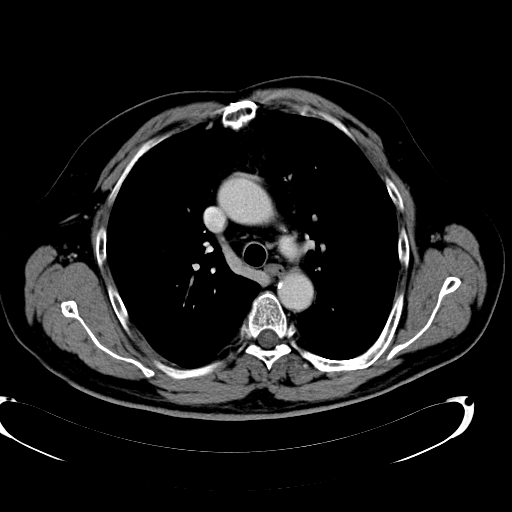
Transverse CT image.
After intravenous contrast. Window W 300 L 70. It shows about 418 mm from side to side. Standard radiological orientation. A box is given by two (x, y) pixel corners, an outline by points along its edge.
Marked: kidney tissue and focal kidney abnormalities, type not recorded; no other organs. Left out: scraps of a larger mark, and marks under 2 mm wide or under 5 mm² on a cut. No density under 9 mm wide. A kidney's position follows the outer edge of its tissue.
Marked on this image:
No kidney is on this slice, which lies about 19 cm above the level of the kidneys.